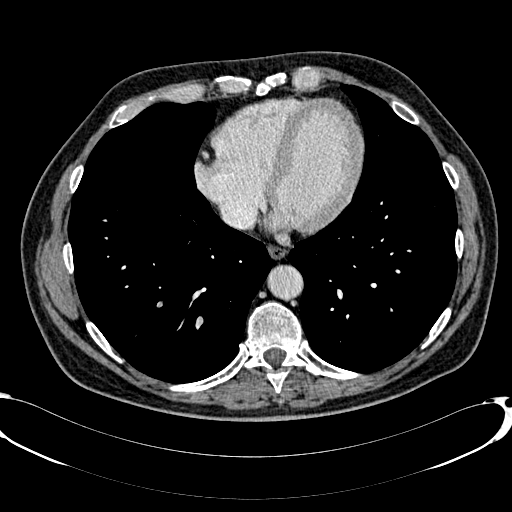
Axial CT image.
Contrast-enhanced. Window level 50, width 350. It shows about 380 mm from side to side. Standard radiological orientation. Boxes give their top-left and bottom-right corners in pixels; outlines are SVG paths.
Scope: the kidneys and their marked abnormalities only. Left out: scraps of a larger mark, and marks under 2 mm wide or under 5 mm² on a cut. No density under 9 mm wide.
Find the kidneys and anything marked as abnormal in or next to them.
The slice lies above the level of the kidneys, by roughly 5 cm; no kidney tissue is cut.